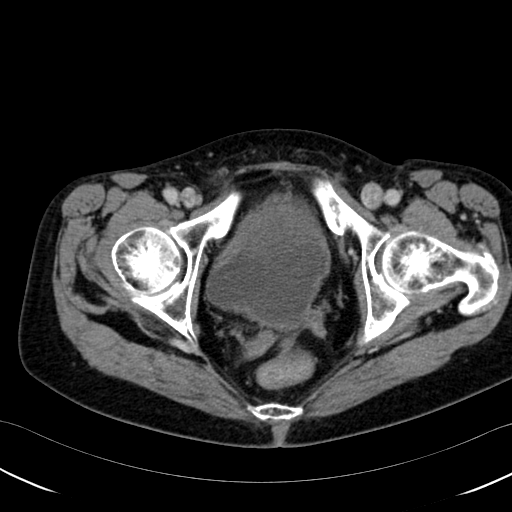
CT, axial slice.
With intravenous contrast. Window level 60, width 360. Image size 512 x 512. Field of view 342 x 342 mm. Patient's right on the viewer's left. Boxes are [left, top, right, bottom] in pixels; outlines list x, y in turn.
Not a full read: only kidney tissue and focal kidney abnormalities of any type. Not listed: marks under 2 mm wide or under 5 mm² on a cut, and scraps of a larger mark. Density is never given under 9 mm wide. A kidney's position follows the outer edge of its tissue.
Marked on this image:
This slice is roughly 14 cm below the level of the kidneys and shows no kidney.